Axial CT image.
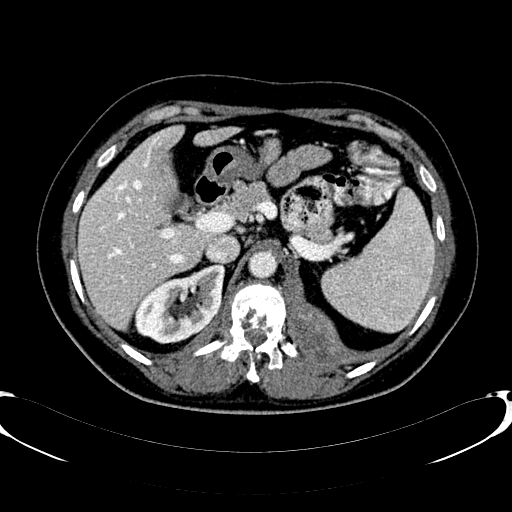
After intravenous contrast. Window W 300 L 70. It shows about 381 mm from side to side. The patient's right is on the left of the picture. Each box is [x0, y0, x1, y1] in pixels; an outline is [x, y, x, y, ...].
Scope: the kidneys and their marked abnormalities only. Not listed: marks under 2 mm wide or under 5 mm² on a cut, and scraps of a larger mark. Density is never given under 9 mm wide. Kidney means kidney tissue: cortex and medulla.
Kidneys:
Right kidney tissue: outline [214, 265, 220, 265, 224, 268, 222, 300, 220, 308, 217, 310, 213, 319, 205, 329, 194, 334, 189, 338, 178, 342, 169, 342, 164, 344, 148, 336, 141, 335, 139, 333, 136, 324, 136, 310, 139, 304, 146, 296, 165, 281, 172, 279, 184, 279, 195, 272, 201, 271, 199, 270]. No left kidney on this image.
The right kidney shows no marked lesion here.